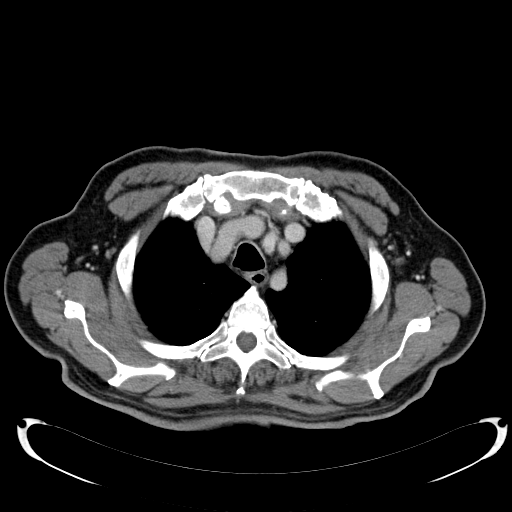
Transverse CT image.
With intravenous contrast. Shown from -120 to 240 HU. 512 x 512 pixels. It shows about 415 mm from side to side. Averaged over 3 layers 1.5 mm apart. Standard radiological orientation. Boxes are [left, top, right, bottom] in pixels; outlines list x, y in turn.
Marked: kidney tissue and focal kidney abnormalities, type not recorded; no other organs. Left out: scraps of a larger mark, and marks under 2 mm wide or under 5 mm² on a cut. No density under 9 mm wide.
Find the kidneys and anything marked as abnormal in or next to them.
This slice is about 27 cm above the level of the kidneys and shows no kidney.